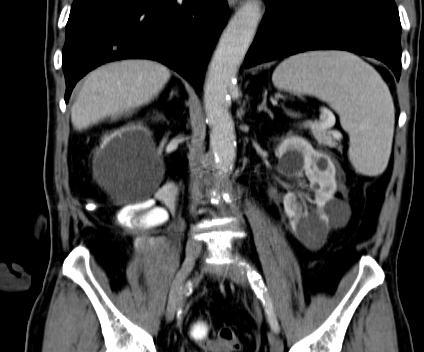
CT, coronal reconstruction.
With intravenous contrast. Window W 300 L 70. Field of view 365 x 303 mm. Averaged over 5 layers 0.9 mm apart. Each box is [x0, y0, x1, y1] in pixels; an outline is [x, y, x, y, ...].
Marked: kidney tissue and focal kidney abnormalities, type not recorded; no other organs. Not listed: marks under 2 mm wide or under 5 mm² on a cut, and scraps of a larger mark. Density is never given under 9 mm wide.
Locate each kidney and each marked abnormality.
Right kidney tissue: outline [118, 128, 121, 130, 120, 132, 121, 136, 116, 138, 112, 138, 106, 144, 102, 145, 104, 136]. Left kidney tissue: outline [279, 135, 302, 136, 309, 141, 320, 153, 325, 155, 335, 155, 338, 164, 338, 187, 335, 192, 335, 199, 332, 199, 327, 202, 323, 208, 325, 214, 328, 217, 328, 223, 317, 214, 310, 214, 298, 221, 295, 227, 294, 234, 286, 228, 286, 225, 290, 223, 284, 208, 284, 196, 287, 192, 296, 191, 297, 195, 303, 200, 305, 207, 310, 211, 316, 206, 312, 197, 314, 195, 311, 192, 321, 187, 317, 183, 309, 187, 306, 175, 302, 172, 299, 172, 299, 169, 304, 163, 304, 158, 300, 150, 297, 150, 295, 148, 288, 148, 282, 157, 278, 159, 278, 141, 276, 136].
Focal lesion of the right kidney, 74 mm, outline [127, 122, 145, 123, 140, 127, 128, 128, 125, 129, 150, 130, 153, 133, 151, 136, 156, 143, 159, 158, 163, 161, 165, 168, 164, 175, 157, 191, 149, 200, 141, 204, 113, 203, 109, 196, 102, 190, 92, 176, 94, 153, 97, 152, 102, 147, 102, 145, 105, 144, 109, 139, 118, 137, 121, 134, 120, 128]; about 15 HU inside, close to water in density, lower than the kidney tissue beside it (about 55 HU).
The left kidney has a focal lesion of 23 mm, medial part, at [273, 191, 288, 219]; average density 5 HU, hypodense to the adjacent parenchyma (105 HU).
Focal lesion of the left kidney, medial part, 23 mm, at [278, 147, 305, 175]; attenuation near 5 HU, near water density, hypodense to the adjacent parenchyma (110 HU).
54 mm focal lesion of the left kidney, lateral lower pole, outline [331, 199, 341, 199, 349, 203, 351, 207, 350, 220, 347, 225, 341, 229, 335, 229, 331, 226, 329, 228, 327, 242, 325, 245, 317, 252, 312, 252, 307, 249, 295, 237, 295, 225, 298, 220, 309, 214, 318, 214, 327, 223, 329, 220, 324, 213, 323, 207, 325, 203]; attenuation near 15 HU, close to water in density, darker than the nearby kidney tissue (about 75 HU).
8 mm focal lesion of the left kidney, at [311, 182, 322, 191].
Focal lesion of the left kidney, at [316, 156, 329, 171]; seen only at its margin on this cut.